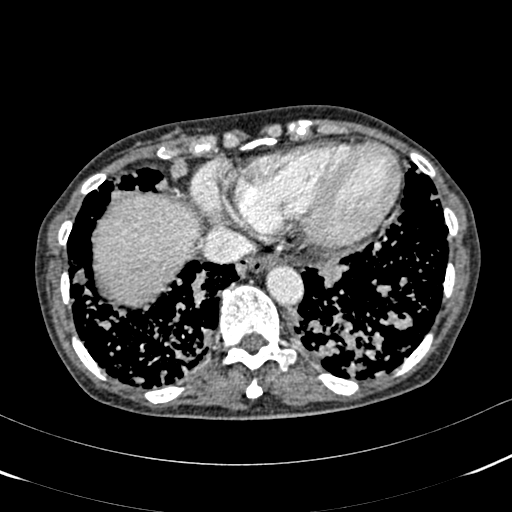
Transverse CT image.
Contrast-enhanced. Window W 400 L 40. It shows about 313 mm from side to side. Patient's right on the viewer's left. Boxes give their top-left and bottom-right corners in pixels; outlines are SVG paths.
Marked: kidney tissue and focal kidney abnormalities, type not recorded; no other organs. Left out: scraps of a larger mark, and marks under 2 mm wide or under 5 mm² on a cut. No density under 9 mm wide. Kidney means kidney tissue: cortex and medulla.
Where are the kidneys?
This slice is roughly 4 cm above the level of the kidneys and shows no kidney.
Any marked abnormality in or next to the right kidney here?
No.
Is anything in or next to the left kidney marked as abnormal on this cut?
No.